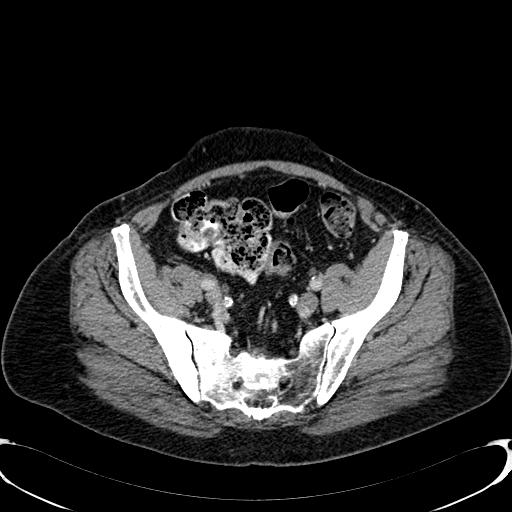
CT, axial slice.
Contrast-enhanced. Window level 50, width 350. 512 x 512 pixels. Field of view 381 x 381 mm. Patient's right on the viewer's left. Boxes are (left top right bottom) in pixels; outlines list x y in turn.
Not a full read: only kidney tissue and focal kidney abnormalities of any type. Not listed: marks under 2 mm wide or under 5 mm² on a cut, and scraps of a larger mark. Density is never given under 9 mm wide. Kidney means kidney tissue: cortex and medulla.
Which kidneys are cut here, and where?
The slice lies below the level of the kidneys, by about 10 cm; no kidney tissue is cut.
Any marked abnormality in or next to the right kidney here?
No.
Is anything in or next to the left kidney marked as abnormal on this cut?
No.